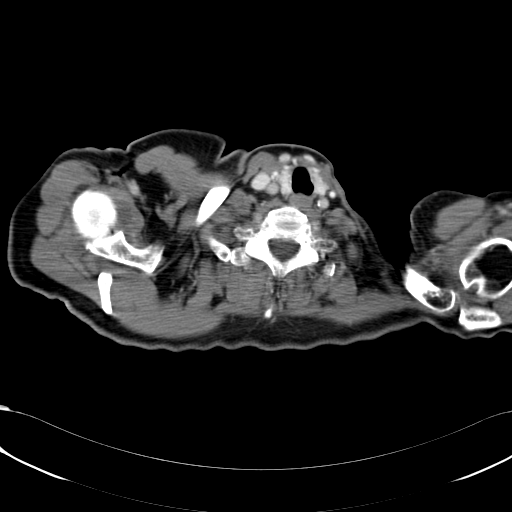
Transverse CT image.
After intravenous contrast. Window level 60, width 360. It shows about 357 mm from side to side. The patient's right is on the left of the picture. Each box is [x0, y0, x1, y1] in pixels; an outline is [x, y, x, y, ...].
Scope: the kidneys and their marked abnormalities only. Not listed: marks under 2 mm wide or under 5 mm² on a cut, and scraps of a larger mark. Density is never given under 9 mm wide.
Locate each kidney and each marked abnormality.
This slice is roughly 28 cm above the level of the kidneys and shows no kidney.